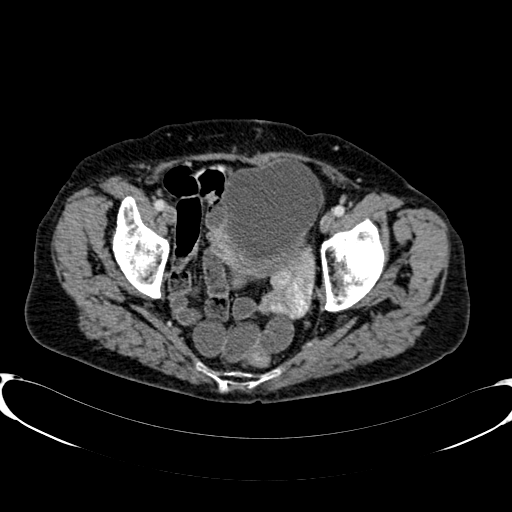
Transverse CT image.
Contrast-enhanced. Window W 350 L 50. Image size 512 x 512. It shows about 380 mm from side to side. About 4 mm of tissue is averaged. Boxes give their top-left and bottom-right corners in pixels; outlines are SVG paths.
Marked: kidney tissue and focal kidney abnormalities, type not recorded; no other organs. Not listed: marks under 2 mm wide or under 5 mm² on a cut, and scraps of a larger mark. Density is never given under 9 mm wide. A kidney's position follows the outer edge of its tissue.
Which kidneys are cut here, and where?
No kidney is on this slice, which lies about 10 cm below the level of the kidney.
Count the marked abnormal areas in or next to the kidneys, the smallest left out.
None.